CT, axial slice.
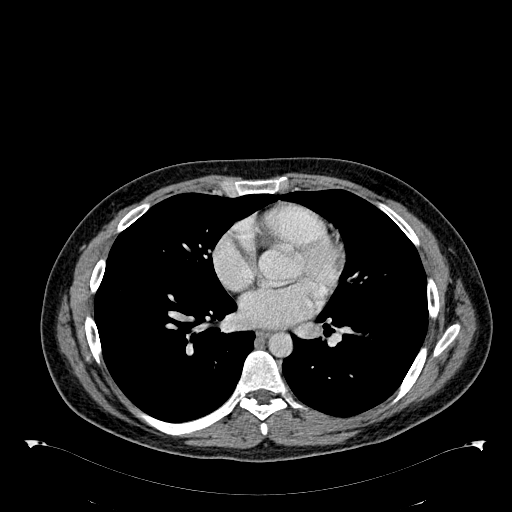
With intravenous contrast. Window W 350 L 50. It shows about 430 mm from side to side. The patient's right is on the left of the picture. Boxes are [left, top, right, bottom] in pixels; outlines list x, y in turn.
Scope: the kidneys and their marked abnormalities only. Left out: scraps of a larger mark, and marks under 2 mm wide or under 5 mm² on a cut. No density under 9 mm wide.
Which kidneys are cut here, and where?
The slice lies above the level of the kidneys, by roughly 12 cm; no kidney tissue is cut.
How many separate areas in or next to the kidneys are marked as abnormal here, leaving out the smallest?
None.